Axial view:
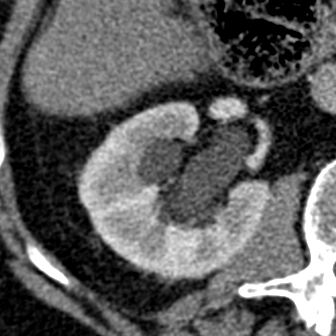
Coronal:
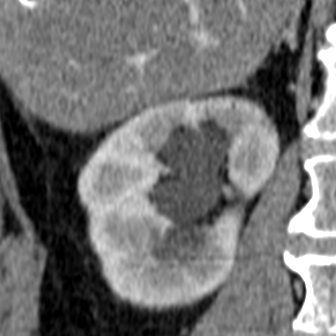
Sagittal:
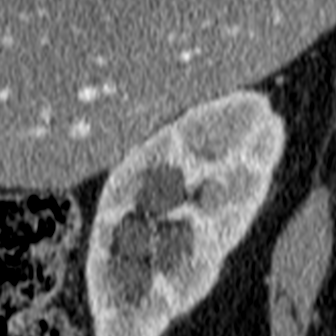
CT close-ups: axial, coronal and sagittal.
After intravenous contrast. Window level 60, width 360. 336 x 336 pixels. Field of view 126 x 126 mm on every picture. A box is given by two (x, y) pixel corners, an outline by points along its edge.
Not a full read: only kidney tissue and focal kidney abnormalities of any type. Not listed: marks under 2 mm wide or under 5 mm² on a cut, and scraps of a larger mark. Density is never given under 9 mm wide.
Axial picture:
The right renal parenchyma is at (77, 101)-(270, 282).
No focal abnormality is recorded in the right kidney on this cut.
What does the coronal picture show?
Right kidney (77, 94)-(282, 311).
No focal abnormality is marked in the right kidney on this image.
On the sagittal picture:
Right kidney (83, 86)-(287, 335).
The right kidney shows no marked focal abnormality here.